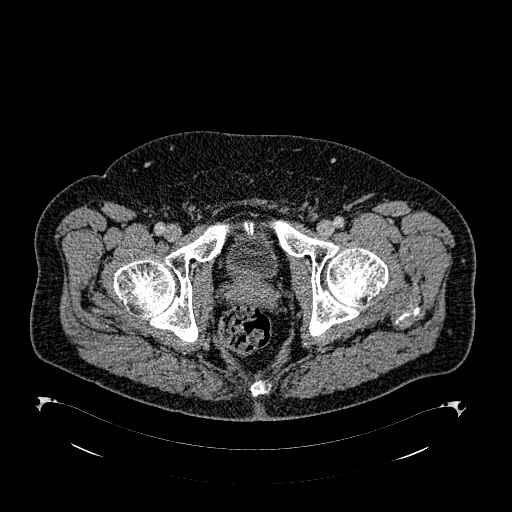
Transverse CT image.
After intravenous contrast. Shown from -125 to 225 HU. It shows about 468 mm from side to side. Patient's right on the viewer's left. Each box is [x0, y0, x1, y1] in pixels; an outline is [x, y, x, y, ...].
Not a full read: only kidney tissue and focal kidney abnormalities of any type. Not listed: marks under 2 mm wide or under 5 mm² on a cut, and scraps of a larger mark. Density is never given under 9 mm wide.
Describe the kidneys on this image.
No kidney is on this slice, which lies about 22 cm below the level of the kidneys.